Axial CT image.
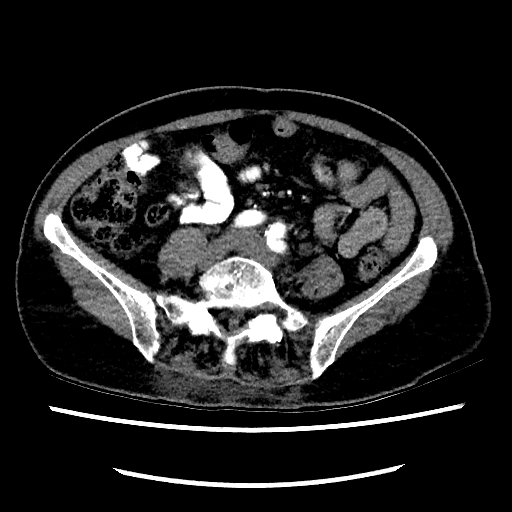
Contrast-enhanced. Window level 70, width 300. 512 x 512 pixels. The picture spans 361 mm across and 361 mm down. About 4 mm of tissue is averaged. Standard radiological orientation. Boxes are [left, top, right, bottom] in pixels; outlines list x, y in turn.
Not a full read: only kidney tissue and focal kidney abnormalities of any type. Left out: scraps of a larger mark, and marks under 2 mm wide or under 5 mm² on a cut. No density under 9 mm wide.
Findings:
No kidney is on this slice, which lies less than 3 cm below the level of the kidneys.